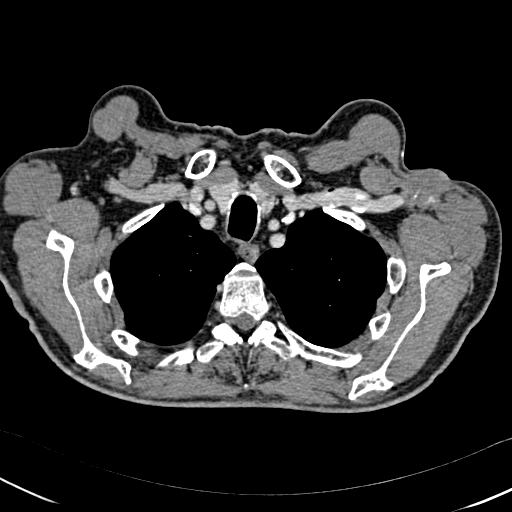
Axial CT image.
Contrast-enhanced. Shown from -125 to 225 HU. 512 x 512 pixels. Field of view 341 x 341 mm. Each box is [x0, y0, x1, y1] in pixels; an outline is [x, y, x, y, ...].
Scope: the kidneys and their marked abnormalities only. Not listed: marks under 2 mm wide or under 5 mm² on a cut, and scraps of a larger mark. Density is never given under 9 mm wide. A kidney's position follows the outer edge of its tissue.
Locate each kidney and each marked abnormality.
This slice is roughly 22 cm above the level of the kidneys and shows no kidney.